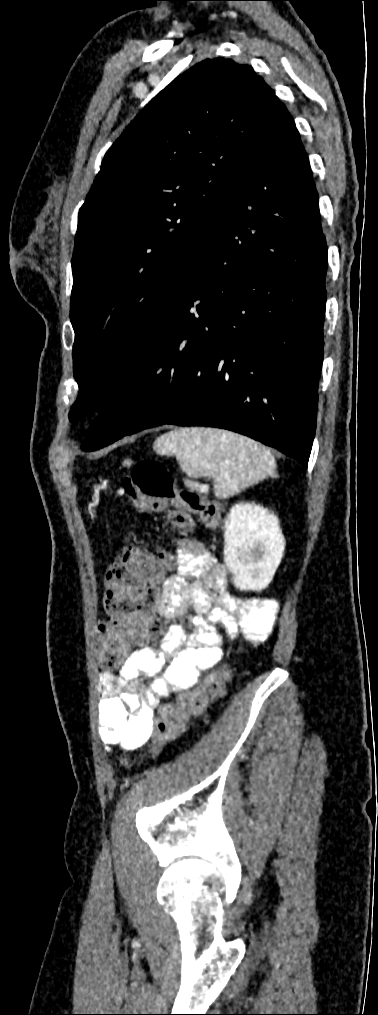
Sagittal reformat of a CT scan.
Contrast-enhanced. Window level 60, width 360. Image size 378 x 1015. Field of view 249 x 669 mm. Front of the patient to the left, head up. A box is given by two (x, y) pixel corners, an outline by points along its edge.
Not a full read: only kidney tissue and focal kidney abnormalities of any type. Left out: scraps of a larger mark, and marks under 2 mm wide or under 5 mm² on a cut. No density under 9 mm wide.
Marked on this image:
The left renal parenchyma is at (221, 498)-(289, 593).
No focal abnormality is marked in the left kidney on this image.